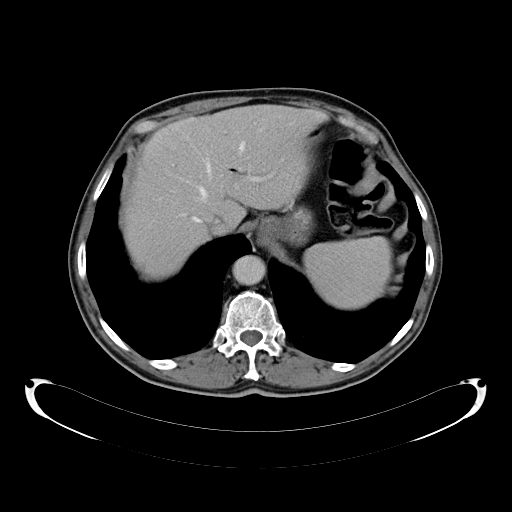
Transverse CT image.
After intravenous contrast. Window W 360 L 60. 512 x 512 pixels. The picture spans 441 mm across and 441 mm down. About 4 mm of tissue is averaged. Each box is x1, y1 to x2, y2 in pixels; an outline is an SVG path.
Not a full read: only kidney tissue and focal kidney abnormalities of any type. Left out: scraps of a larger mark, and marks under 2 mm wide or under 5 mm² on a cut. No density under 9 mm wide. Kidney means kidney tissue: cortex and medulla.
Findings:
No kidney is on this slice, which lies less than 3 cm above the level of the kidneys.